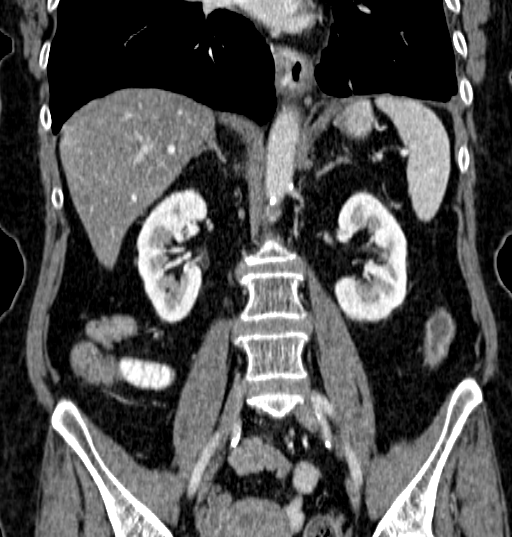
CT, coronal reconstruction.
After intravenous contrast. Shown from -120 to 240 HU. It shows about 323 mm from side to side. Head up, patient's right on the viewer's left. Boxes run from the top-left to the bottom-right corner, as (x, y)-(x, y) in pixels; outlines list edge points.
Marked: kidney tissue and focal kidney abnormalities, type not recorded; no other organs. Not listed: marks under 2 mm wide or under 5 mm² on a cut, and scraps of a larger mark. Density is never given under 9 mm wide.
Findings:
Right kidney tissue: (136, 188)-(209, 325). Left kidney (334, 191)-(408, 323).
No focal abnormality is marked in either kidney on this image.